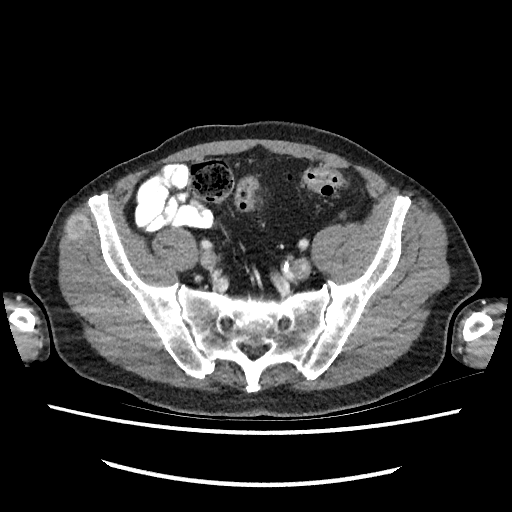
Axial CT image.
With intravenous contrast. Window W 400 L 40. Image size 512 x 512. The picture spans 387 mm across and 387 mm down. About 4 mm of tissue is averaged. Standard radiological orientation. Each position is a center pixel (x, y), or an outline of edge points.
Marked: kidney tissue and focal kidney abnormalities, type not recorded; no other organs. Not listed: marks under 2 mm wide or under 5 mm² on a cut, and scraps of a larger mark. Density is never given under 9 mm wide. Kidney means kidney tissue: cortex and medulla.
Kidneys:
No kidney is on this slice, which lies about 11 cm below the level of the kidney.